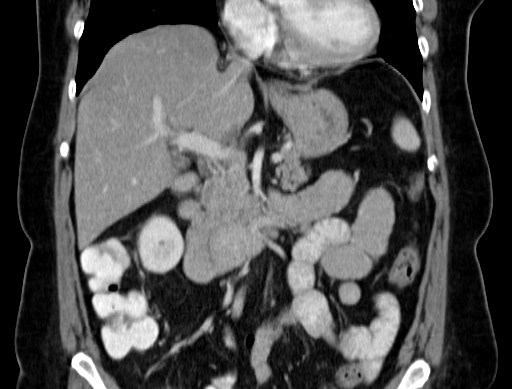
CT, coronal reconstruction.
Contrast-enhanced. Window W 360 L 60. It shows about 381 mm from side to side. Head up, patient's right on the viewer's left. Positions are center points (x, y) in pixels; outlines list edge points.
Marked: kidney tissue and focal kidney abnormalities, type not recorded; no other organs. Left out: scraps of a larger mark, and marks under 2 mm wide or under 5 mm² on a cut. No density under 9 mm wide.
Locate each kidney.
Right kidney tissue: outline (156, 216) (165, 216) (170, 218) (175, 223) (183, 240) (183, 251) (179, 261) (176, 266) (165, 274) (154, 274) (148, 271) (142, 265) (140, 252) (138, 249) (138, 237) (142, 227) (149, 220). The left kidney is not seen on this cut.
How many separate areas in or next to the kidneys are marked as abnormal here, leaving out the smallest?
One.
Focal abnormality of the right kidney, at center (161, 244); smaller than 5 mm in this plane.